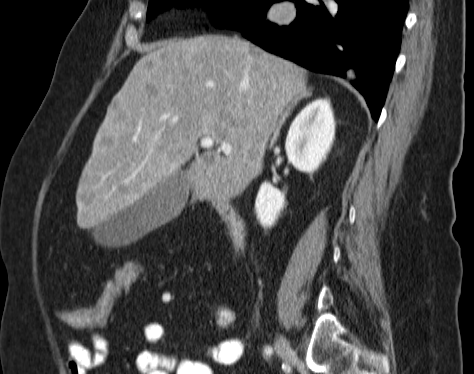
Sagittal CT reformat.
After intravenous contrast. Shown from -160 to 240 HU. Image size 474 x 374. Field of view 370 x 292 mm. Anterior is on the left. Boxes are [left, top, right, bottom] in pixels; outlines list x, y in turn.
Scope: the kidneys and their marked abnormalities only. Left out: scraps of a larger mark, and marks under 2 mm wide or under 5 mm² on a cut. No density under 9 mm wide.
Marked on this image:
Right kidney tissue: in two parts, outline [265, 182, 273, 184, 276, 188, 281, 190, 283, 192, 285, 201, 282, 211, 274, 225, 271, 227, 265, 227, 261, 224, 257, 217, 255, 206, 258, 192, 260, 190, 261, 185] and outline [320, 98, 328, 100, 333, 111, 335, 122, 334, 139, 332, 147, 323, 163, 314, 173, 306, 174, 297, 171, 289, 163, 287, 153, 285, 150, 285, 143, 289, 129, 293, 121, 307, 106].
No abnormality is recorded in the right kidney on this cut.